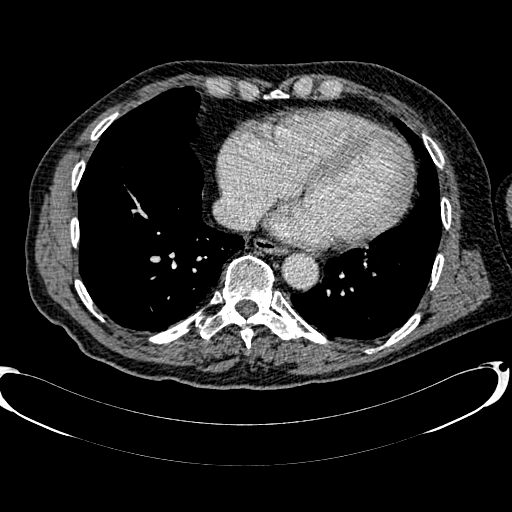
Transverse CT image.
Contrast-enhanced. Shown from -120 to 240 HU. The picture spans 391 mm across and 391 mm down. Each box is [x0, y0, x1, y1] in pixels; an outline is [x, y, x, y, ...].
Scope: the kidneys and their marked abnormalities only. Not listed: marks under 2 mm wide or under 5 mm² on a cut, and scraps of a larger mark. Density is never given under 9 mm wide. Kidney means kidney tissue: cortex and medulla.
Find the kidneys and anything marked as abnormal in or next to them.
The slice lies above the level of the kidneys, by roughly 8 cm; no kidney tissue is cut.